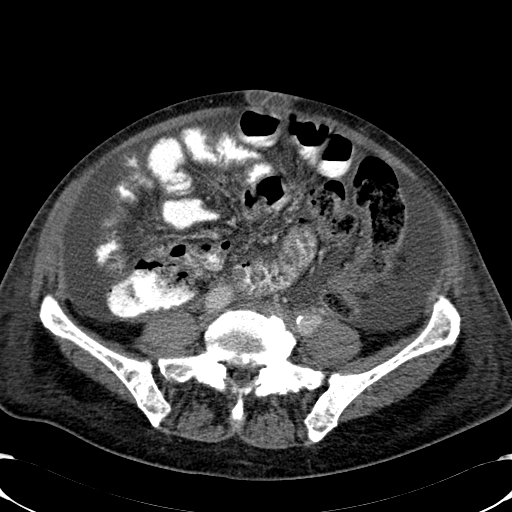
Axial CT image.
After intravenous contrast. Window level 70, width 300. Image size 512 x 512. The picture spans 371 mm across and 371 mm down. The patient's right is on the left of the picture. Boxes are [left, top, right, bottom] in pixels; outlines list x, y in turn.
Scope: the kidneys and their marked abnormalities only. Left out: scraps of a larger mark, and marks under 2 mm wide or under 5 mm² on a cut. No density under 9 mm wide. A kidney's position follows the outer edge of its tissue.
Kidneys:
This slice is about 3 cm below the level of the kidneys and shows no kidney.